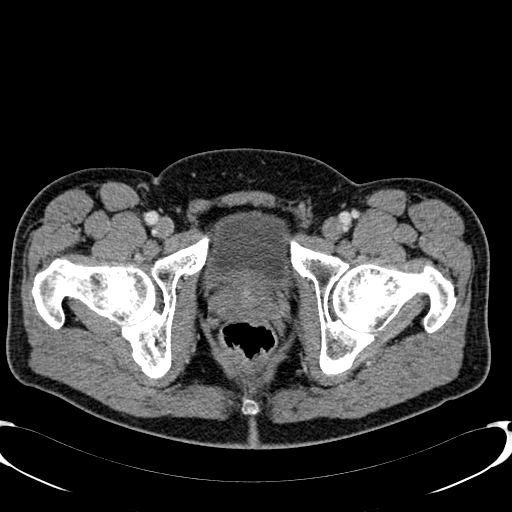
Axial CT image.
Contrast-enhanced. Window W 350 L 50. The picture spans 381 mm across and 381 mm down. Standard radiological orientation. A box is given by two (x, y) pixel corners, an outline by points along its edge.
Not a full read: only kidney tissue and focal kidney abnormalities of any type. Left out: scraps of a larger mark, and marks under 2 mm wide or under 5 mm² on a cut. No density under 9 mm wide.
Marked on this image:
The slice lies below the level of the kidneys, by about 21 cm; no kidney tissue is cut.